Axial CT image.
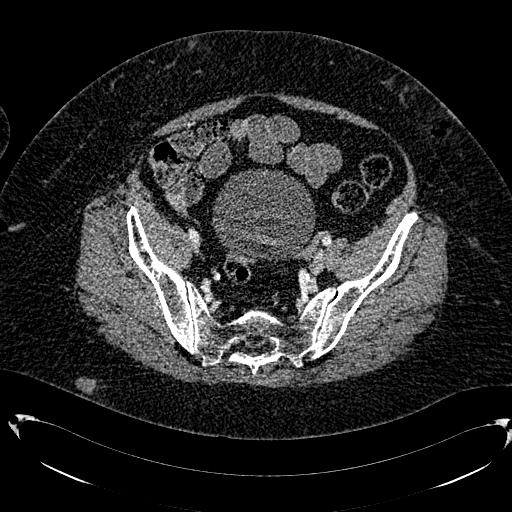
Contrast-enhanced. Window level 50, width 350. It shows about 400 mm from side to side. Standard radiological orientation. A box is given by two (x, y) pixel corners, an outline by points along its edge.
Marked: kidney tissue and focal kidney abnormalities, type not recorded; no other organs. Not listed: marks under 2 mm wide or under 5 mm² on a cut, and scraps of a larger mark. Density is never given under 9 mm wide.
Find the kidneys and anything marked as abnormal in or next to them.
This slice is about 7 cm below the level of the kidneys and shows no kidney.